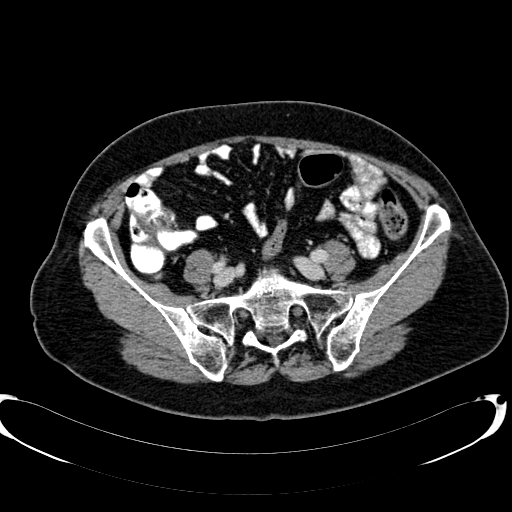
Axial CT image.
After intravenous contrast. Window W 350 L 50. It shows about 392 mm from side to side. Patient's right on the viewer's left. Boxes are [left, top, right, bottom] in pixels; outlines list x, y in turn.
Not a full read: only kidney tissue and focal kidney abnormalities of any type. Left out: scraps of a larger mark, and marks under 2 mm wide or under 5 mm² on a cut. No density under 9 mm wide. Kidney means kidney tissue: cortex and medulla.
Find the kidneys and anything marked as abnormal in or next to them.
No kidney is on this slice, which lies about 6 cm below the level of the kidneys.